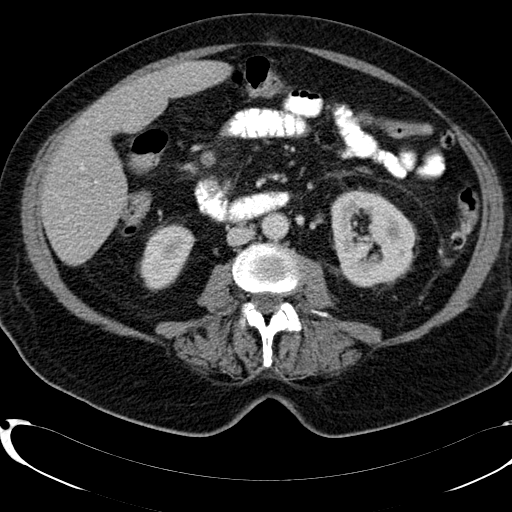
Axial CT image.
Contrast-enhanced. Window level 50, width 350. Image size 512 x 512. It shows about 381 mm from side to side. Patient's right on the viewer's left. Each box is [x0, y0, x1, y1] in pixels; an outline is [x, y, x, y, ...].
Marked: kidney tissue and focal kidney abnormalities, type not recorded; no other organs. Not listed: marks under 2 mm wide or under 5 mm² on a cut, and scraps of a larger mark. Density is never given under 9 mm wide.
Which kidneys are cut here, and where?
The right renal parenchyma is at [138, 222, 197, 292], cut through its lower third. Left kidney [330, 189, 417, 290].
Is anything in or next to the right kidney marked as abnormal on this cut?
No. The right kidney shows no marked abnormality here.
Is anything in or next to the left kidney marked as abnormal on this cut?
None to list on this cut.